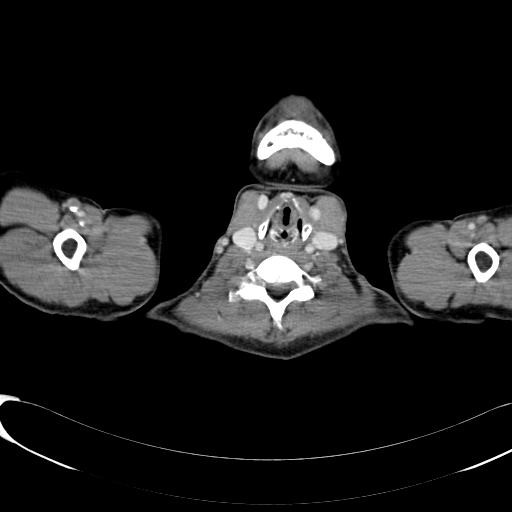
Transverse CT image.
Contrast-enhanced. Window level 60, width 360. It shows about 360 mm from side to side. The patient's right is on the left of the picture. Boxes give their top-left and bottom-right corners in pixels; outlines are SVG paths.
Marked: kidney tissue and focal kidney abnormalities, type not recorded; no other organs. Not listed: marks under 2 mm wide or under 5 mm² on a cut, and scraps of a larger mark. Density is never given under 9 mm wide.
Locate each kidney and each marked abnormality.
This slice is about 28 cm above the level of the kidneys and shows no kidney.